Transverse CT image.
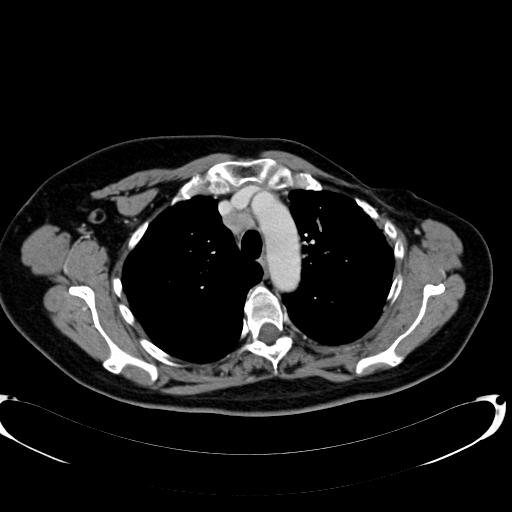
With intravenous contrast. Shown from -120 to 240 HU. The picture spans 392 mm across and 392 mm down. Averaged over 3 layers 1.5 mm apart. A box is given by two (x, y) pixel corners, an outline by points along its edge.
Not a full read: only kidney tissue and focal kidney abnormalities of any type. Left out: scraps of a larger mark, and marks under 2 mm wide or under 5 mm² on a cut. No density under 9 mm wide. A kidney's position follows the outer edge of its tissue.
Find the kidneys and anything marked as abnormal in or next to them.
No kidney is on this slice, which lies about 20 cm above the level of the kidneys.